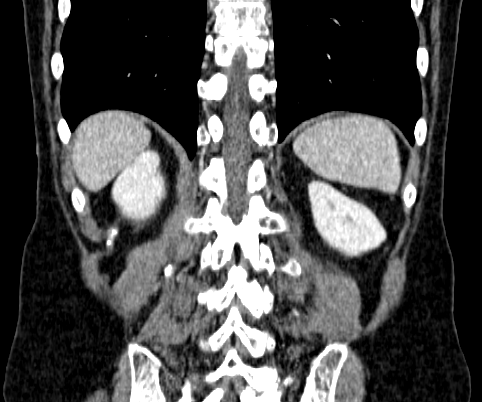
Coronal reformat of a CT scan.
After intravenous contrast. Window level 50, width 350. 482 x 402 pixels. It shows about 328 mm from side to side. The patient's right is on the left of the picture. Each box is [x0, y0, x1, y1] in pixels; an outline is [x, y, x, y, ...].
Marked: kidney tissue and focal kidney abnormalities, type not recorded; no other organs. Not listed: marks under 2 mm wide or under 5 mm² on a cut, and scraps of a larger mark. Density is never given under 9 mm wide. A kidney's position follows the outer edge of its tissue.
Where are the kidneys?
The right renal parenchyma is at [110, 148, 166, 223]. Left kidney tissue: [307, 179, 387, 256].
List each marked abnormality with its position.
No focal abnormality is marked in either kidney on this image.